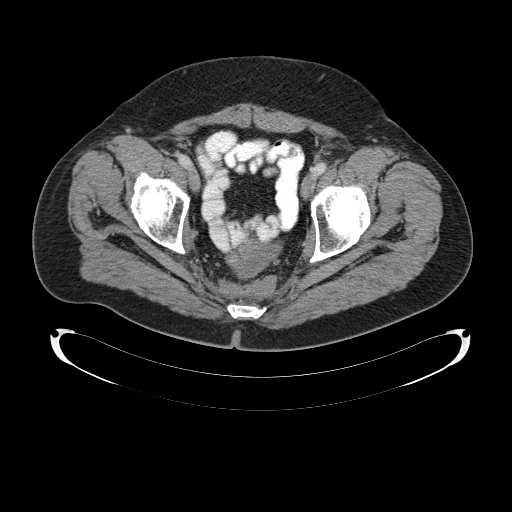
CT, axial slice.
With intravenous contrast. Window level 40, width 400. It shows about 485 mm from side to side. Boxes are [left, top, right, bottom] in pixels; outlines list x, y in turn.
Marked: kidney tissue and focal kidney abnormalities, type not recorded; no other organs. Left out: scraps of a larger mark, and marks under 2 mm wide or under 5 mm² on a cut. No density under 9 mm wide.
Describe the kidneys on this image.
This slice is about 13 cm below the level of the kidneys and shows no kidney.